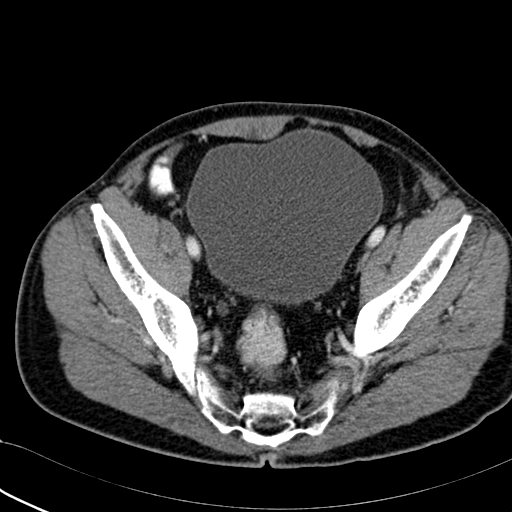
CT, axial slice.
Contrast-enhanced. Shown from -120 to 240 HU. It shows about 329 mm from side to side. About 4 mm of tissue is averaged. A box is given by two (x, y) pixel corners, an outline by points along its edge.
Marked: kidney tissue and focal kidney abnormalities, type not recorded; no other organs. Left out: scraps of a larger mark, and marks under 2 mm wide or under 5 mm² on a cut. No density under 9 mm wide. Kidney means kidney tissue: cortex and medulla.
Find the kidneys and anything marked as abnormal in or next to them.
This slice is about 12 cm below the level of the kidney and shows no kidney.